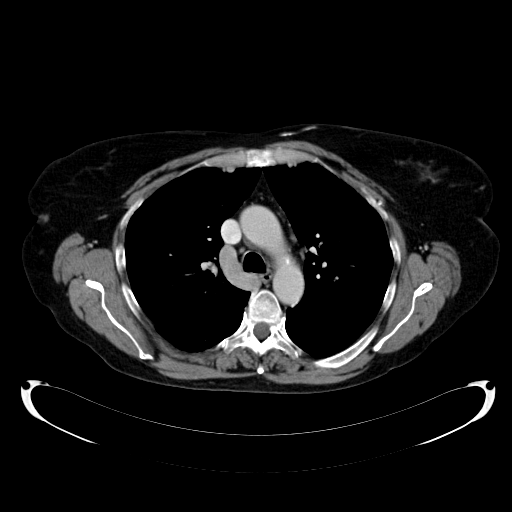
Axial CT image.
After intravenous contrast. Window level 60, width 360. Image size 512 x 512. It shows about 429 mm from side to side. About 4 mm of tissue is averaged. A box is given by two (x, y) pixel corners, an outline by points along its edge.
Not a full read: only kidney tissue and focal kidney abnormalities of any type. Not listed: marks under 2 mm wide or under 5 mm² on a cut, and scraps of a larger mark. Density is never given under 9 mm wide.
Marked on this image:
This slice is roughly 17 cm above the level of the kidney and shows no kidney.